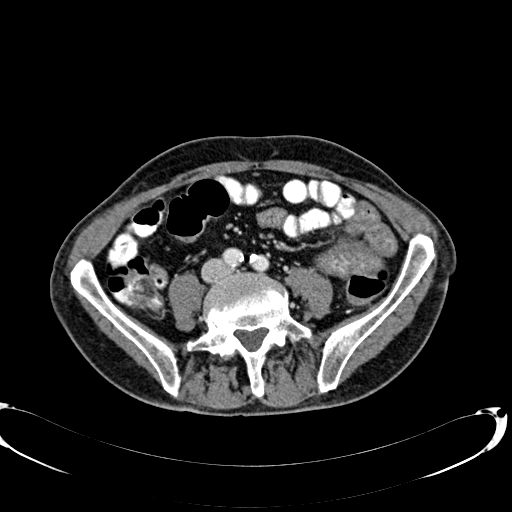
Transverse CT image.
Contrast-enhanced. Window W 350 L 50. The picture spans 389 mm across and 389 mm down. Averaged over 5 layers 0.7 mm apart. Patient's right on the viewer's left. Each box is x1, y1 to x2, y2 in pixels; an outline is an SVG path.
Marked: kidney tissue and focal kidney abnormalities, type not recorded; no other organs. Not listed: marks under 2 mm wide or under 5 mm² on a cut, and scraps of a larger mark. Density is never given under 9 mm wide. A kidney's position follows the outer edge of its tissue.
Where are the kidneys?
The slice lies below the level of the kidney, by roughly 4 cm; no kidney tissue is cut.
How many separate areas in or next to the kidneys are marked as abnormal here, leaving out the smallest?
None.